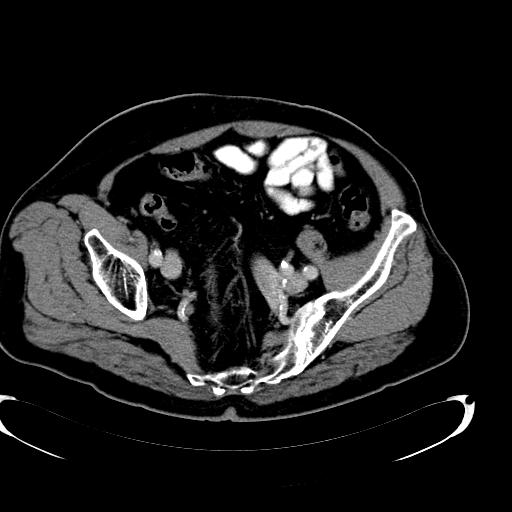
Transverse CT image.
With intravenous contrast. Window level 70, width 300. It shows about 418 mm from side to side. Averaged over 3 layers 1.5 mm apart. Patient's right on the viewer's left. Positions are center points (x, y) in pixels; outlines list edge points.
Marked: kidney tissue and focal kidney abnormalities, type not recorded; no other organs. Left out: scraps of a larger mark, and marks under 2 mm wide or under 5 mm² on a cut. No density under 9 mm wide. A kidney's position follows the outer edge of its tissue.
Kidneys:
The slice lies below the level of the kidneys, by roughly 9 cm; no kidney tissue is cut.